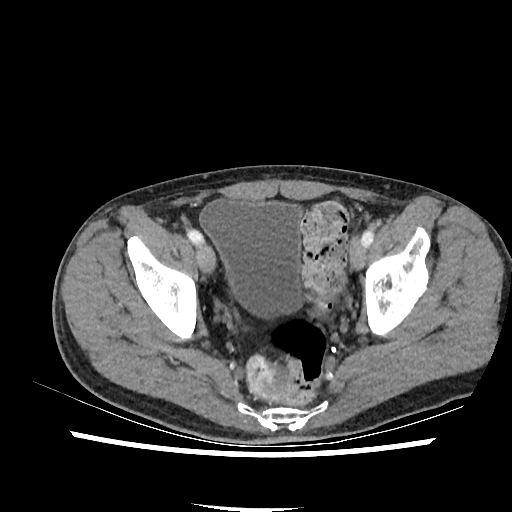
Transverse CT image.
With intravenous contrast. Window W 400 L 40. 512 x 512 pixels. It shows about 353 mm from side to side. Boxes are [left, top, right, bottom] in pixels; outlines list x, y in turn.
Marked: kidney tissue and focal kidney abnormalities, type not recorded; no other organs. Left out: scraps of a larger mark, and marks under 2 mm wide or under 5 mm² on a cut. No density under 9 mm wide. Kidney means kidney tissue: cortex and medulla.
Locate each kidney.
This slice is about 15 cm below the level of the kidneys and shows no kidney.
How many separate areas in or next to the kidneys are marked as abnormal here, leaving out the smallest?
None.